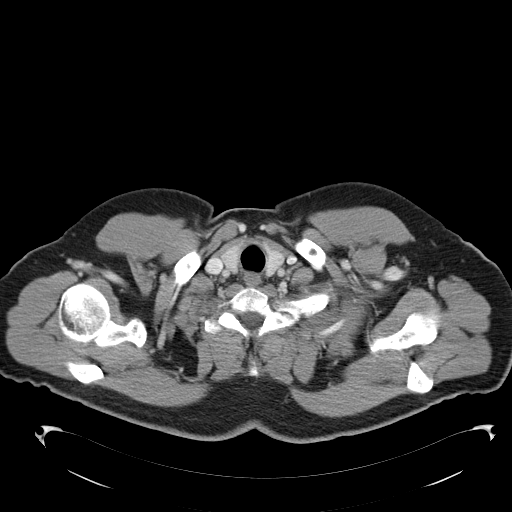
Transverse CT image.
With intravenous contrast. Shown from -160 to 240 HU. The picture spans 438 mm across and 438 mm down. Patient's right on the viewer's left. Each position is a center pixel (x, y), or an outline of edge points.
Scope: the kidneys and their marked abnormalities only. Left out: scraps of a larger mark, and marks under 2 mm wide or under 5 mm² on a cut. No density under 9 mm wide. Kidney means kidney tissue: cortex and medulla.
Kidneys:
The slice lies above the level of the kidneys, by about 28 cm; no kidney tissue is cut.